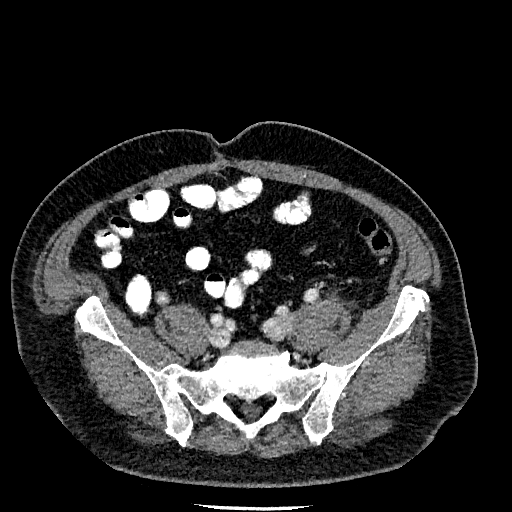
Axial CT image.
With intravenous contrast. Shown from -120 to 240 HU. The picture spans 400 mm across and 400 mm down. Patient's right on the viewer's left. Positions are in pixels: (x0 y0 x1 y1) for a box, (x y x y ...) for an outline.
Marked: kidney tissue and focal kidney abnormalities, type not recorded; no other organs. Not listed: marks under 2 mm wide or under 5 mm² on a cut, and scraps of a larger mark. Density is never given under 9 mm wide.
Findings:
The slice lies below the level of the kidney, by about 6 cm; no kidney tissue is cut.